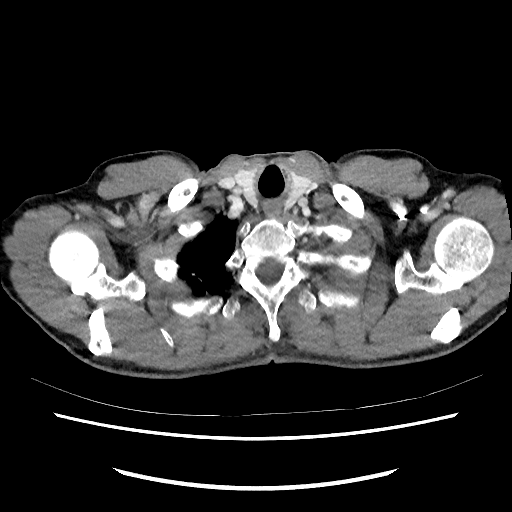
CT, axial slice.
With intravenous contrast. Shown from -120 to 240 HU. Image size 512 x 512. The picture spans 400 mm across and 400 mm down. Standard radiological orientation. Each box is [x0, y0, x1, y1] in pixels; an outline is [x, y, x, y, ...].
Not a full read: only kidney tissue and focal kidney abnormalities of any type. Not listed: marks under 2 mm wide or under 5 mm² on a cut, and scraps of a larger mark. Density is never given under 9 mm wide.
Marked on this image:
This slice is about 27 cm above the level of the kidneys and shows no kidney.